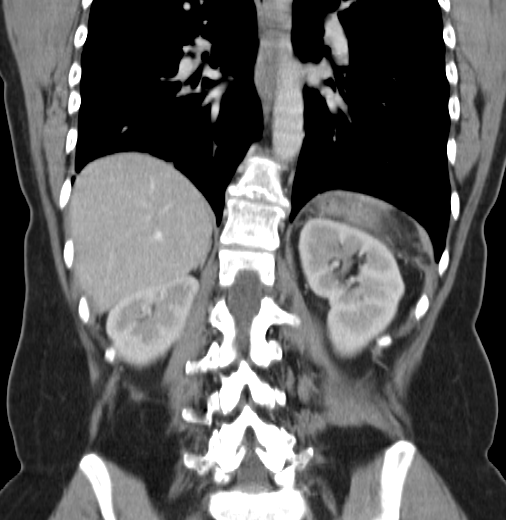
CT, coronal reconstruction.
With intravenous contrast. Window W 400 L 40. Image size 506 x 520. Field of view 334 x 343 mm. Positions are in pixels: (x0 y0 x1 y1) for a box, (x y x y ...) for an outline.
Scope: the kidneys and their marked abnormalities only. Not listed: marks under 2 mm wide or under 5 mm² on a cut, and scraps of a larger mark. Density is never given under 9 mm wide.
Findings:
Right kidney tissue: outline (190 276 194 277 198 281 199 288 192 303 187 322 174 345 161 358 149 364 131 365 124 362 115 350 106 332 106 323 109 312 122 298 132 295 150 286 165 284 173 280). Left kidney tissue: outline (314 218 324 218 332 220 362 230 382 242 394 257 399 267 400 276 404 284 404 293 397 306 394 318 387 329 358 352 347 357 341 357 336 352 331 339 328 322 330 306 329 301 311 290 309 283 304 275 302 267 301 257 299 253 301 234 305 225).
No focal abnormality is marked in either kidney on this image.